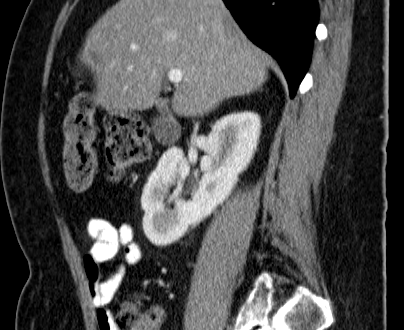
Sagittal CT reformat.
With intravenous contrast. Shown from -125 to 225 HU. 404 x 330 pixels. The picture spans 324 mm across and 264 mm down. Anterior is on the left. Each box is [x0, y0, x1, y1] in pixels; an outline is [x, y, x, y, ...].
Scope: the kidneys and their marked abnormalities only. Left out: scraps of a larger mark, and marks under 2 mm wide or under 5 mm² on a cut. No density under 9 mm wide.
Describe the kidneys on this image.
Right kidney tissue: [139, 109, 262, 249].
No abnormality is recorded in the right kidney on this cut.